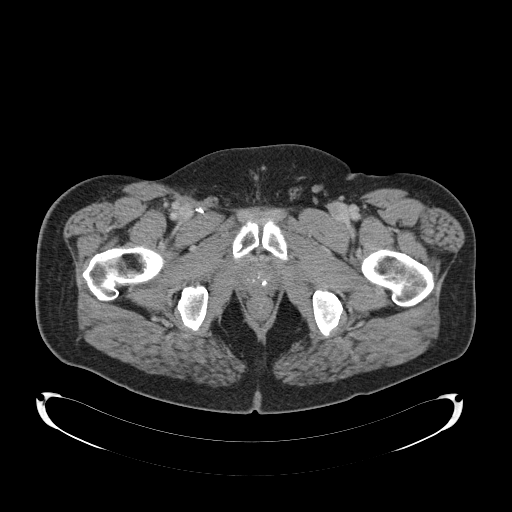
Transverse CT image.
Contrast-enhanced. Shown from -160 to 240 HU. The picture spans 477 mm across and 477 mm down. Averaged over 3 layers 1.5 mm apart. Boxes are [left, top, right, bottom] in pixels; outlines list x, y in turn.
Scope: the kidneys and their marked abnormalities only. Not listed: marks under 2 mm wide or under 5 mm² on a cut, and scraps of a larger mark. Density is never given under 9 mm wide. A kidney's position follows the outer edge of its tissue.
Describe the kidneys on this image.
No kidney is on this slice, which lies about 23 cm below the level of the kidneys.